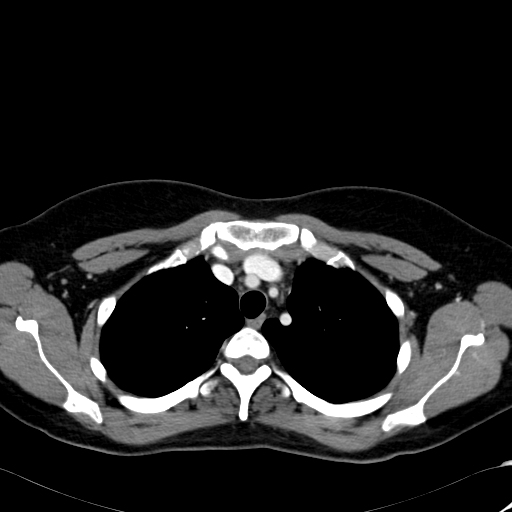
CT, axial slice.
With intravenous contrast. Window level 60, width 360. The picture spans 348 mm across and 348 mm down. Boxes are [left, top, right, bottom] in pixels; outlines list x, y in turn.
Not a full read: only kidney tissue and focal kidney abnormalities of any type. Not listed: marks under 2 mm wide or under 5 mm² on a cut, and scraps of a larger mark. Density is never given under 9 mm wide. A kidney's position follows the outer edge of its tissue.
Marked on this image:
No kidney is on this slice, which lies about 21 cm above the level of the kidneys.